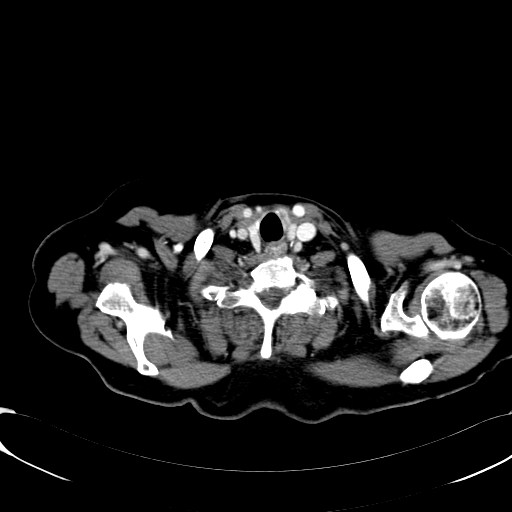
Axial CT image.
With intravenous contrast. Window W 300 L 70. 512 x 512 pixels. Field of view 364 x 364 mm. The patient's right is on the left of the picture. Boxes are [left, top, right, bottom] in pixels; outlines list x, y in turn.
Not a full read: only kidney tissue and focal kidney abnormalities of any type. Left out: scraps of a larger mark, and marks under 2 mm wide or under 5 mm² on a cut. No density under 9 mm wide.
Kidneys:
The slice lies above the level of the kidneys, by about 29 cm; no kidney tissue is cut.